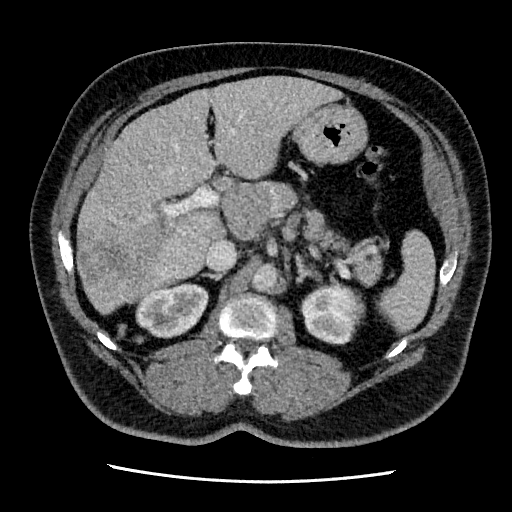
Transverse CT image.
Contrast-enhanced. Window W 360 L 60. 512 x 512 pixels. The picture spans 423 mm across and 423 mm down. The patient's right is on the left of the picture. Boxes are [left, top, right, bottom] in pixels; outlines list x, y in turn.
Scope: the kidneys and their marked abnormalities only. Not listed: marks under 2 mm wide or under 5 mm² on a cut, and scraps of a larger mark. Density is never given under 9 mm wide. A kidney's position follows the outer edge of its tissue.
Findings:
Right kidney tissue: [135, 282, 210, 340], at the level of its upper third. The left renal parenchyma is at [301, 285, 357, 347], at the level of its upper third.
No lesion is recorded in either kidney on this cut.